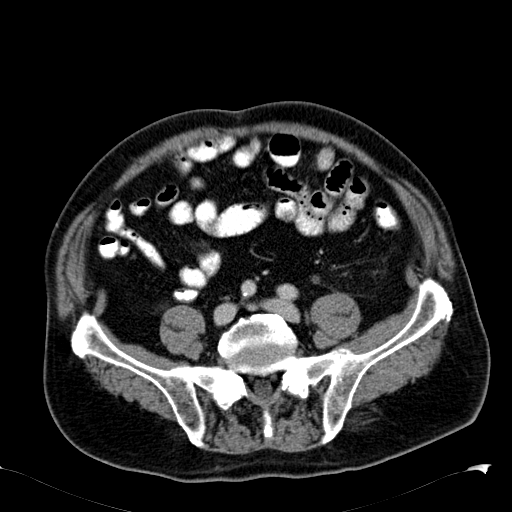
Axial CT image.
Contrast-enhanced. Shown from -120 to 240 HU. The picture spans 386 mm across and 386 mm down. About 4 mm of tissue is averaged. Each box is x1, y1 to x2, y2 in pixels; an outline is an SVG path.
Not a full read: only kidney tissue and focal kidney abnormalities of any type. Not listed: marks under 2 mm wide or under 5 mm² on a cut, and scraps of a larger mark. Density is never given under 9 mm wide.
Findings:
The slice lies below the level of the kidney, by roughly 3 cm; no kidney tissue is cut.